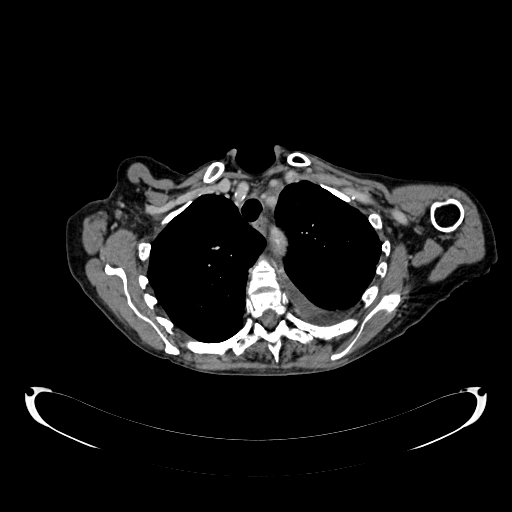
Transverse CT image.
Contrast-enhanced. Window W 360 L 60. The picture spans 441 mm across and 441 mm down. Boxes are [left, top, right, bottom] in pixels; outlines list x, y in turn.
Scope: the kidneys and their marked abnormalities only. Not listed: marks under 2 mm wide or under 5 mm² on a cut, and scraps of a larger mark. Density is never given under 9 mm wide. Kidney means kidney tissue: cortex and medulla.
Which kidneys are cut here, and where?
This slice is roughly 18 cm above the level of the kidneys and shows no kidney.
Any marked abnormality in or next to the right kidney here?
No.
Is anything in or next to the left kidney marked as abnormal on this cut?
No.